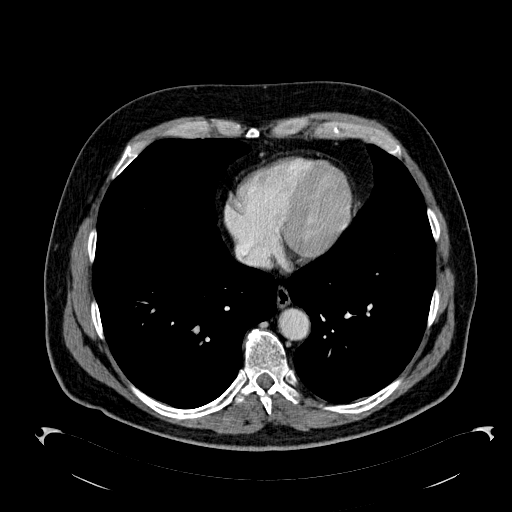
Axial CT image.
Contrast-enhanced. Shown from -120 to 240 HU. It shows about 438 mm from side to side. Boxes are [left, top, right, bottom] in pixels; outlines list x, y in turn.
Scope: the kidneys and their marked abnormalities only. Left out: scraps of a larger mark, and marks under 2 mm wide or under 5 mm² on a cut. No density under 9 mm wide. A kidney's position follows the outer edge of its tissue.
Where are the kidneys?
This slice is about 9 cm above the level of the kidneys and shows no kidney.
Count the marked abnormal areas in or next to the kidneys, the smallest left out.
None.